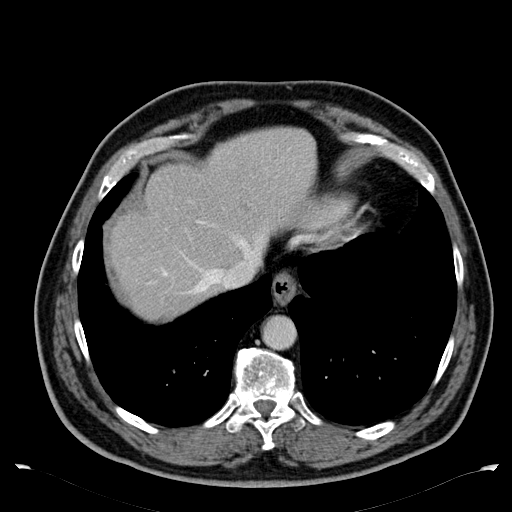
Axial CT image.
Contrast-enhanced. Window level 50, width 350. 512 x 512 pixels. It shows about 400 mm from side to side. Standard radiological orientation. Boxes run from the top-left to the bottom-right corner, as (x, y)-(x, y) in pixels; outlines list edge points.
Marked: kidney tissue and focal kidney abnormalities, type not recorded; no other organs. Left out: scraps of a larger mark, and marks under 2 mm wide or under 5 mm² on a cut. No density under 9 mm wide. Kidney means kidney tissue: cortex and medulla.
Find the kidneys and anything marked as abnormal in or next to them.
No kidney is on this slice, which lies about 4 cm above the level of the kidneys.